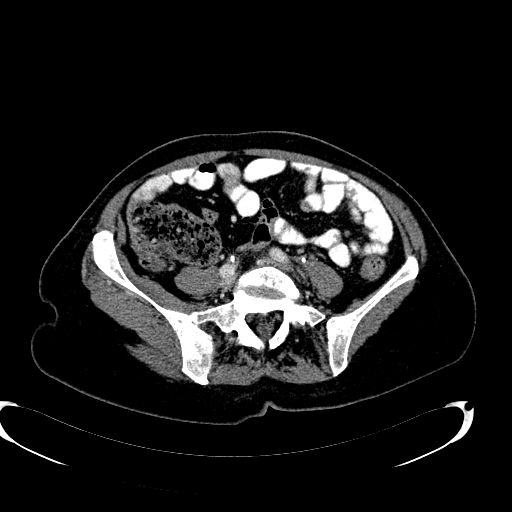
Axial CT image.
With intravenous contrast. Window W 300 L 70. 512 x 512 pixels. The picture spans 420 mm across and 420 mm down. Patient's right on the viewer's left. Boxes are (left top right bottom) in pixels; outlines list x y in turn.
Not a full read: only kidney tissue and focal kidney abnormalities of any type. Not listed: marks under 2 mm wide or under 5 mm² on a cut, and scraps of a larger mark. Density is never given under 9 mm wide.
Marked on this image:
This slice is about 7 cm below the level of the kidneys and shows no kidney.